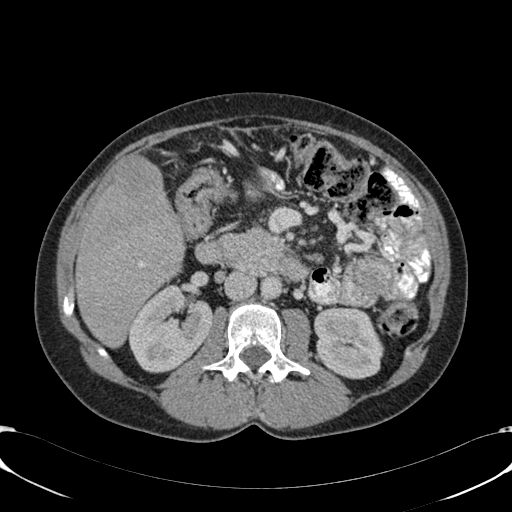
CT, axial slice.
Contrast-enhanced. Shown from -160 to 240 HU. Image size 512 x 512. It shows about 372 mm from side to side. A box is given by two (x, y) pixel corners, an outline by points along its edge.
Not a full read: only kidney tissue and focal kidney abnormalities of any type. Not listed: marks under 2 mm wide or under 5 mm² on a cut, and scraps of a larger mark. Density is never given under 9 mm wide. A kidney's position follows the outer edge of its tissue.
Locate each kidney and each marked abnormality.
Right kidney tissue: outline (168, 285) (178, 286) (181, 289) (183, 294) (183, 302) (182, 305) (179, 306) (181, 307) (181, 313) (173, 312) (168, 316) (178, 319) (180, 322) (179, 327) (180, 328) (187, 316) (188, 307) (190, 307) (192, 305) (191, 304) (206, 302) (209, 304) (212, 313) (212, 330) (207, 339) (186, 362) (179, 367) (163, 374) (151, 374) (144, 371) (140, 367) (134, 353) (131, 352) (131, 347) (129, 347) (129, 334) (131, 326) (141, 308); the slice crosses its middle third. Left kidney tissue: outline (330, 309) (355, 309) (363, 312) (370, 318) (375, 329) (376, 335) (383, 346) (383, 357) (380, 361) (380, 369) (375, 375) (371, 377) (362, 378) (346, 378) (341, 374) (329, 370) (320, 359) (317, 352) (317, 342) (320, 337) (316, 334) (314, 329) (314, 320) (320, 314) (329, 311), at the level of its lower third.
No focal abnormality is marked in either kidney on this image.